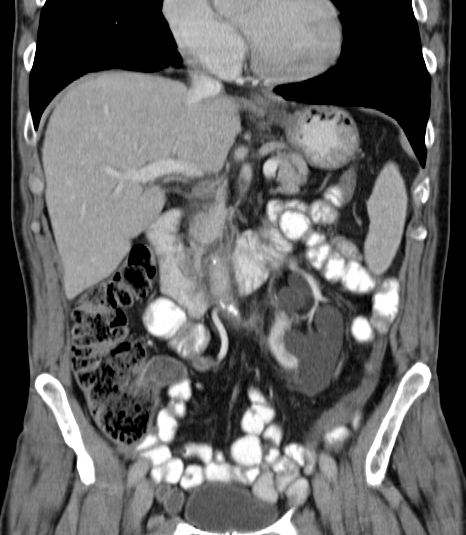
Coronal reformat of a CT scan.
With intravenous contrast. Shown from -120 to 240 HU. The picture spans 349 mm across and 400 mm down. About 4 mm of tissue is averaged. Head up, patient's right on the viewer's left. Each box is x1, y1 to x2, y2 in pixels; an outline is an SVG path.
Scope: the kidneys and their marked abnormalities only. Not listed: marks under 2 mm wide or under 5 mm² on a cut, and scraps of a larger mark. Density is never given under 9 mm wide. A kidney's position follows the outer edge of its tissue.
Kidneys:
The right kidney is not seen on this cut. Left kidney tissue: outline M280 315L288 317L289 319V329L286 333L285 344L288 347L289 351L298 359L297 367L283 366L275 359L268 347L270 338L269 330L274 324L276 318Z.
No focal abnormality is marked in the left kidney on this image.